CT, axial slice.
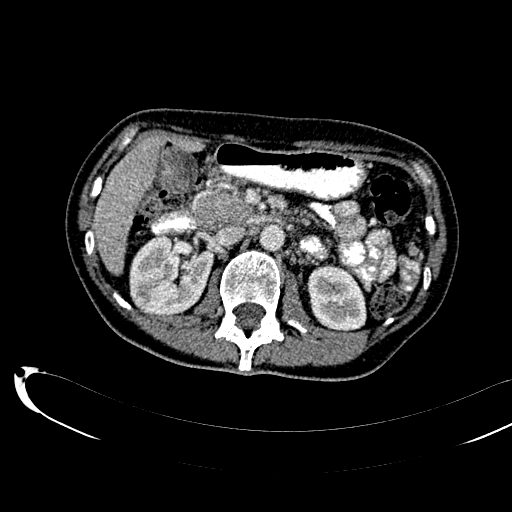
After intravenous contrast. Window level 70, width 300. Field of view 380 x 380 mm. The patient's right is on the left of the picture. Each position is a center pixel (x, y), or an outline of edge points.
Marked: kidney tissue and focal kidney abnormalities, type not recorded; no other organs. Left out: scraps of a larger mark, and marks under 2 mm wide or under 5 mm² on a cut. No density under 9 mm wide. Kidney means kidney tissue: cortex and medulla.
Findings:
Right kidney tissue: outline (160, 236) (166, 236) (170, 238) (171, 254) (168, 255) (170, 256) (176, 256) (178, 260) (178, 276) (177, 280) (175, 281) (176, 284) (181, 282) (182, 276) (185, 274) (187, 264) (191, 260) (193, 260) (195, 257) (200, 256) (202, 253) (210, 253) (213, 255) (212, 269) (210, 270) (210, 274) (207, 277) (206, 286) (203, 289) (201, 296) (190, 309) (182, 311) (178, 314) (148, 313) (147, 311) (141, 309) (133, 300) (131, 295) (131, 288) (129, 287) (131, 285) (129, 280) (131, 279) (132, 261) (135, 258) (137, 252) (152, 238); the slice crosses its interpolar region. Left kidney tissue: outline (326, 265) (345, 269) (353, 276) (353, 278) (356, 280) (357, 285) (360, 287) (362, 294) (364, 295) (366, 307) (366, 321) (364, 326) (360, 329) (350, 331) (330, 329) (329, 327) (322, 325) (315, 317) (313, 310) (311, 309) (310, 303) (309, 280) (311, 274) (315, 269) (325, 267), at the level of its lower pole.
Lesion of the right kidney, at center (144, 288); only its edge is cut here.
The left kidney shows no marked lesion here.